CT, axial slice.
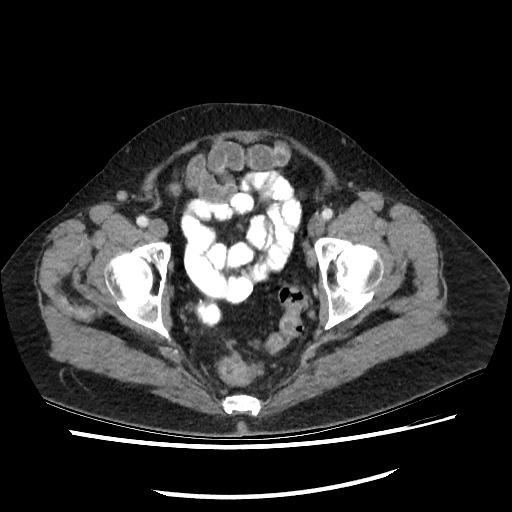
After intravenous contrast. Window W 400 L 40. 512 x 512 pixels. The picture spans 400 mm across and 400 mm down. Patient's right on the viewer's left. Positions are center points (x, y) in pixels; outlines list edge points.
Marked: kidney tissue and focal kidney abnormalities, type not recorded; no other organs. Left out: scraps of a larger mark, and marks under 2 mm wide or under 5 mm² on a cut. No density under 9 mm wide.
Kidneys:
This slice is about 12 cm below the level of the kidneys and shows no kidney.